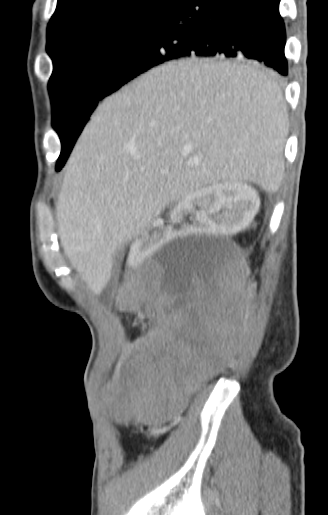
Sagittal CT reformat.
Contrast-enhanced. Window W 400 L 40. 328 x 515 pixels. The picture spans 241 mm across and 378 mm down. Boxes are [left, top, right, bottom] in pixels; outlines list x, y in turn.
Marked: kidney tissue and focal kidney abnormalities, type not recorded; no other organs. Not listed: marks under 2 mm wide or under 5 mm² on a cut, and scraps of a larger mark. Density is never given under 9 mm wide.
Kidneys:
Right kidney tissue: outline [224, 182, 245, 184, 251, 187, 259, 196, 259, 208, 253, 218, 253, 221, 247, 229, 240, 233, 235, 233, 232, 235, 219, 234, 211, 236, 188, 236, 181, 238, 165, 247, 159, 253, 142, 262, 141, 266, 138, 269, 134, 271, 128, 269, 128, 254, 131, 250, 131, 245, 135, 238, 146, 229, 151, 229, 154, 227, 163, 227, 169, 219, 169, 208, 173, 202, 182, 200, 185, 196, 187, 196, 197, 188, 202, 188, 205, 186, 211, 186].
No lesion is recorded in the right kidney on this cut.